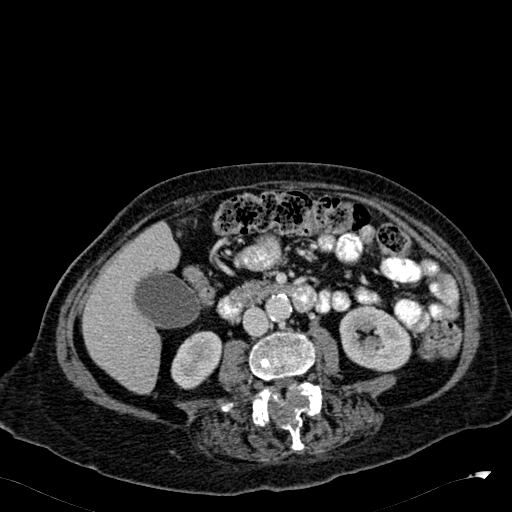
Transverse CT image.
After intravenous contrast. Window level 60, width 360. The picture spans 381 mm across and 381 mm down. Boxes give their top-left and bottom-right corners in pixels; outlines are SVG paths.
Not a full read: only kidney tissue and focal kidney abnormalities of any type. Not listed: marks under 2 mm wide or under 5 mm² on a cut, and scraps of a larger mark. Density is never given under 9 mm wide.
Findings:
Right kidney tissue: x1=170 y1=329 x2=224 y2=391, at the level of its lower pole. Left kidney x1=338 y1=304 x2=413 y2=373.
No focal abnormality is marked in either kidney on this image.